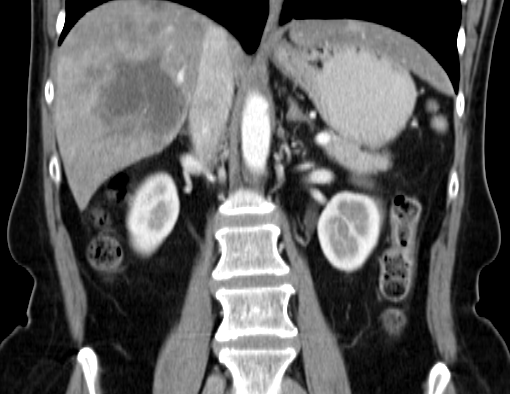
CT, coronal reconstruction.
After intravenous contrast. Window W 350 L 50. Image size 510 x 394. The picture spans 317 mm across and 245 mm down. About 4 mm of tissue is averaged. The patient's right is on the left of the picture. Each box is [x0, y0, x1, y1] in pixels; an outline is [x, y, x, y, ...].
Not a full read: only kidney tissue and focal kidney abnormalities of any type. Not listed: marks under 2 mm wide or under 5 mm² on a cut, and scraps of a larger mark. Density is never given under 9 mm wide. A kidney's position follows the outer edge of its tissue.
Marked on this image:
The right renal parenchyma is at [125, 171, 182, 256]. Left kidney [315, 191, 386, 273].
No focal lesion is recorded in either kidney on this cut.